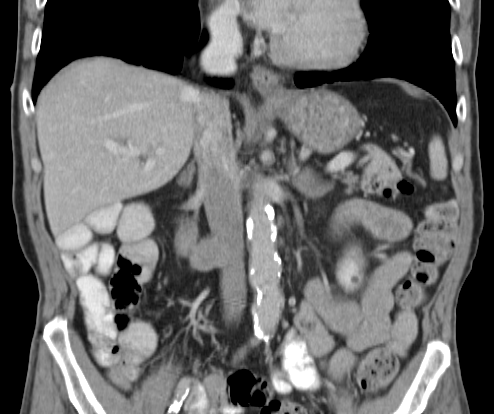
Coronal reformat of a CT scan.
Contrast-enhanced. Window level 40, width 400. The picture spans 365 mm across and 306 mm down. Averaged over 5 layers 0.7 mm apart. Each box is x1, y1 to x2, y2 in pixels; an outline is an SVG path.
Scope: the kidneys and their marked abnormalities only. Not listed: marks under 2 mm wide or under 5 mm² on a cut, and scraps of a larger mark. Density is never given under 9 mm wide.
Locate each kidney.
No right kidney on this image. Left kidney tissue: x1=335 y1=246 x2=364 y2=292.
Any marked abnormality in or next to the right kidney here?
No.
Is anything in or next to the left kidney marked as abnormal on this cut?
Yes. Abnormality of the left kidney, lower pole, 7 x 6 mm, at x1=349 y1=275 x2=360 y2=285.